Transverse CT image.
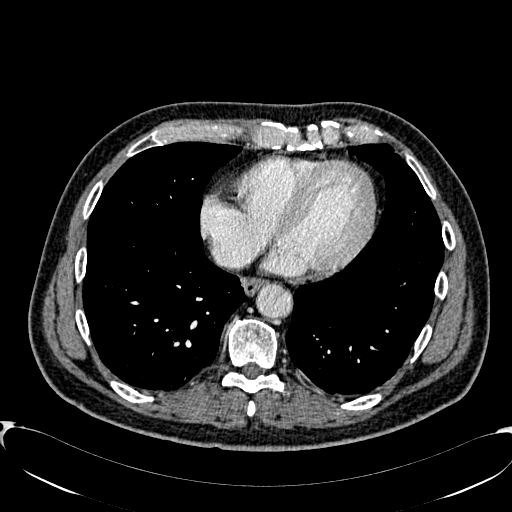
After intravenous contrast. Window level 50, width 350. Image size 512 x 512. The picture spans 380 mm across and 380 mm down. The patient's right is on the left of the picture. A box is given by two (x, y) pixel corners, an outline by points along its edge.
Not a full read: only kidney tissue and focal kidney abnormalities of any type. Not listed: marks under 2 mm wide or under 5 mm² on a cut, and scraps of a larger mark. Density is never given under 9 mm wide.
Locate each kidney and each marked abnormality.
This slice is roughly 8 cm above the level of the kidney and shows no kidney.